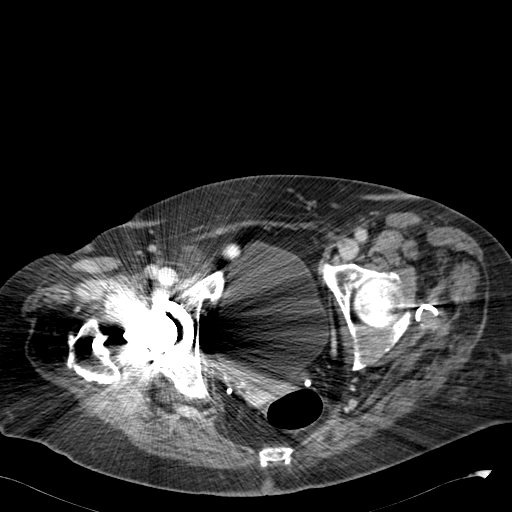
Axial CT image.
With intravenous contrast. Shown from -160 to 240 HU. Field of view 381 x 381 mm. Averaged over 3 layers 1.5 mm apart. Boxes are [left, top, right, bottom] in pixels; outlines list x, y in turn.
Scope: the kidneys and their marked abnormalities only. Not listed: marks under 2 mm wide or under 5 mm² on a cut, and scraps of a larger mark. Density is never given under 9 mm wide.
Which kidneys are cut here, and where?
The slice lies below the level of the kidneys, by roughly 14 cm; no kidney tissue is cut.
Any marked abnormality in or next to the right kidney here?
No.
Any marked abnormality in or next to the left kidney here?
No.